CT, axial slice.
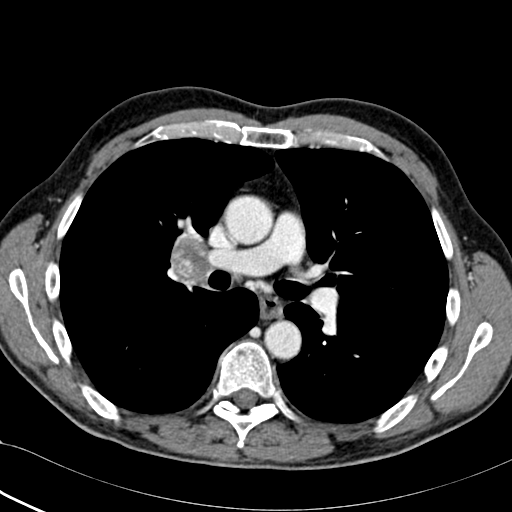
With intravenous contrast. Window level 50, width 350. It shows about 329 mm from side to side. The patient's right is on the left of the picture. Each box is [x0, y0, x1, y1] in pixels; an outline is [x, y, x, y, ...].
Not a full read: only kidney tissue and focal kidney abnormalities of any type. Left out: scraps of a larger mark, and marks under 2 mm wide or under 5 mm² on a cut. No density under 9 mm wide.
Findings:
This slice is about 15 cm above the level of the kidney and shows no kidney.